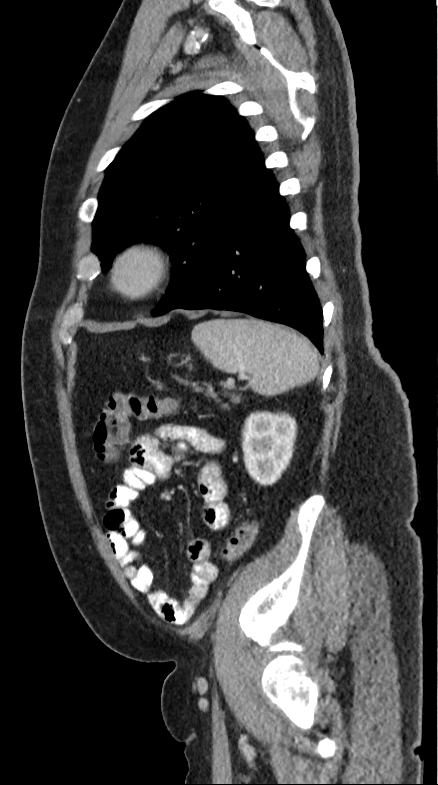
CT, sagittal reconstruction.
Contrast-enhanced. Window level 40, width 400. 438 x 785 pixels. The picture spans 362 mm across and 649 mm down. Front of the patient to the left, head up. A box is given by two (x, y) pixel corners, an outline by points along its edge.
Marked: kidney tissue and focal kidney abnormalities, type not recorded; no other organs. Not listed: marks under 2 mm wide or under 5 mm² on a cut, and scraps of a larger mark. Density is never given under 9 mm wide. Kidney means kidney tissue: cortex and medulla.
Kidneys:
Left kidney tissue: outline (256, 411) (268, 411) (273, 413) (286, 412) (294, 418) (298, 426) (293, 459) (288, 469) (281, 478) (271, 486) (261, 486) (256, 483) (249, 475) (244, 463) (242, 449) (242, 430) (247, 418) (253, 412).
The left kidney shows no marked focal lesion here.